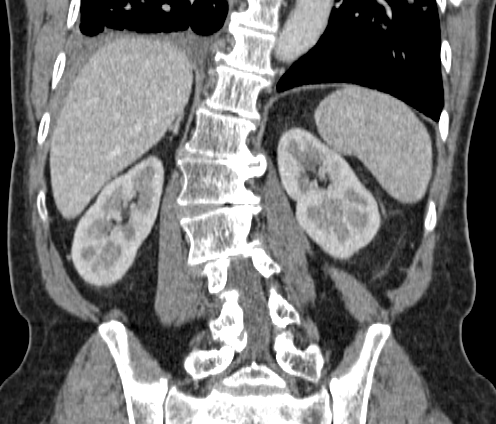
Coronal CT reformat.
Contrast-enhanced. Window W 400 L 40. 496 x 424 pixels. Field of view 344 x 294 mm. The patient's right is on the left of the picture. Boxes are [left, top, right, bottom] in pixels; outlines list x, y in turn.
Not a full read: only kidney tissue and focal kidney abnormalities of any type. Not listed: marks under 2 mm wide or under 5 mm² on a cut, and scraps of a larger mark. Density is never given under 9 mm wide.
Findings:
Right kidney tissue: outline [147, 158, 157, 158, 164, 169, 164, 182, 160, 196, 160, 201, 154, 215, 150, 231, 140, 245, 139, 249, 134, 255, 134, 259, 124, 272, 121, 279, 109, 286, 105, 286, 100, 283, 94, 283, 83, 277, 73, 262, 72, 244, 75, 232, 78, 229, 80, 221, 99, 198, 102, 191, 108, 184, 120, 175, 124, 175, 130, 169, 133, 169]. Left kidney tissue: outline [294, 128, 303, 128, 309, 134, 312, 134, 320, 141, 322, 141, 327, 147, 341, 154, 348, 164, 348, 166, 375, 199, 380, 214, 380, 227, 371, 237, 369, 242, 350, 257, 336, 257, 334, 255, 331, 255, 314, 240, 313, 237, 306, 231, 297, 218, 298, 203, 294, 201, 293, 198, 288, 194, 288, 192, 284, 188, 282, 176, 278, 171, 278, 149, 280, 139, 289, 130, 292, 130].
No abnormality is recorded in either kidney on this cut.